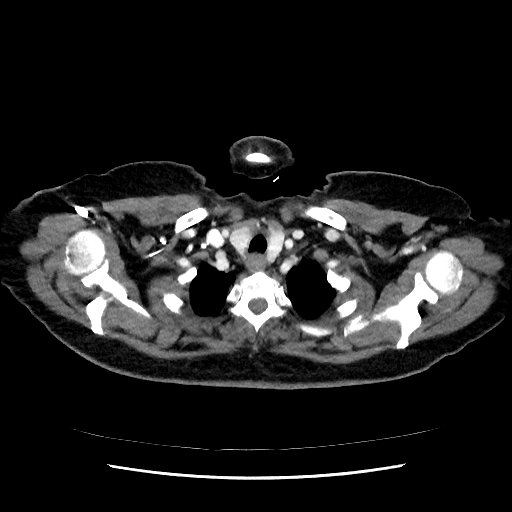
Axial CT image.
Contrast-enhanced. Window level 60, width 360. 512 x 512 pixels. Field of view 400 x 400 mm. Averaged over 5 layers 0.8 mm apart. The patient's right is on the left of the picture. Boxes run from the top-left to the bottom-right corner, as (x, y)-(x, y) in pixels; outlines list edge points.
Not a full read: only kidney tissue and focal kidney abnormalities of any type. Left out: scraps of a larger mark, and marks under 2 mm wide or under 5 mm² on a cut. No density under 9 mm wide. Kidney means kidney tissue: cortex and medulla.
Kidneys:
The slice lies above the level of the kidneys, by roughly 20 cm; no kidney tissue is cut.